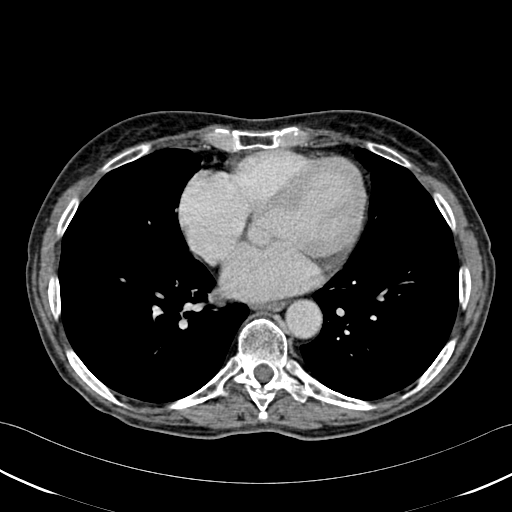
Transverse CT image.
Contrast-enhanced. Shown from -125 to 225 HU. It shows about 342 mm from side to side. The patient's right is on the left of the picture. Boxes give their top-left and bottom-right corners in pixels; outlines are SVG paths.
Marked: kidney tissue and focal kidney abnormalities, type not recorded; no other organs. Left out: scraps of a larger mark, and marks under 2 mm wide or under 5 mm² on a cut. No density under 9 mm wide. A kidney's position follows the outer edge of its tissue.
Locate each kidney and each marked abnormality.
The slice lies above the level of the kidneys, by about 10 cm; no kidney tissue is cut.